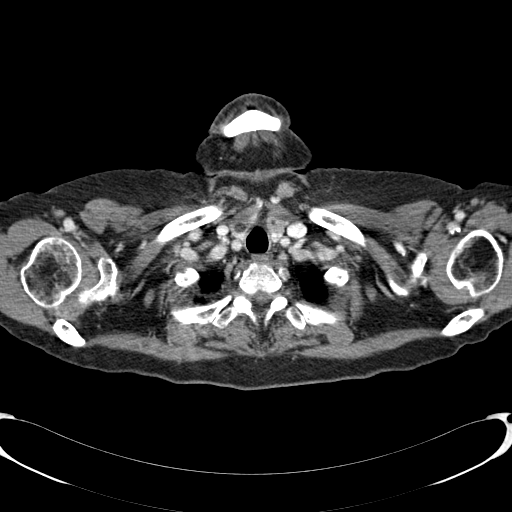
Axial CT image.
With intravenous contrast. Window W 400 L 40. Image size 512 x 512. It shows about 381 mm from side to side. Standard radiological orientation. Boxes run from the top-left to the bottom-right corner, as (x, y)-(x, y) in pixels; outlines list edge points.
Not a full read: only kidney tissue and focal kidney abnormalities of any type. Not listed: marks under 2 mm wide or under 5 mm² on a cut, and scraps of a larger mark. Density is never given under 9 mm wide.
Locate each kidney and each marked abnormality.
No kidney is on this slice, which lies roughly 26 cm above the level of the kidney.